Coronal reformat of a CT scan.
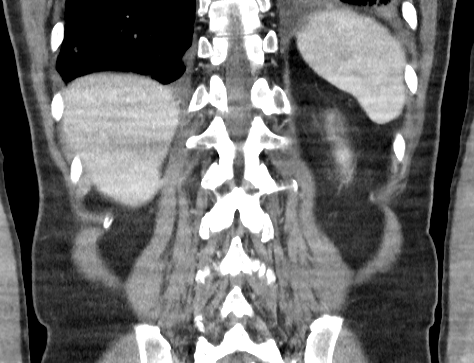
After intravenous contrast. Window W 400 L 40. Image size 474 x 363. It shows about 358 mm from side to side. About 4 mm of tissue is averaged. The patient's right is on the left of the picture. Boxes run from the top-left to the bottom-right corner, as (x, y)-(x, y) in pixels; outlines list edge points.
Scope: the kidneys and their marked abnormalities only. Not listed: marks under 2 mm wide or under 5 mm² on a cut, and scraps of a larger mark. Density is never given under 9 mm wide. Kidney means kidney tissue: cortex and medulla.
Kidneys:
The right kidney is not seen on this cut. Left kidney tissue: (330, 142)-(351, 171).
The left kidney shows no marked focal lesion here.